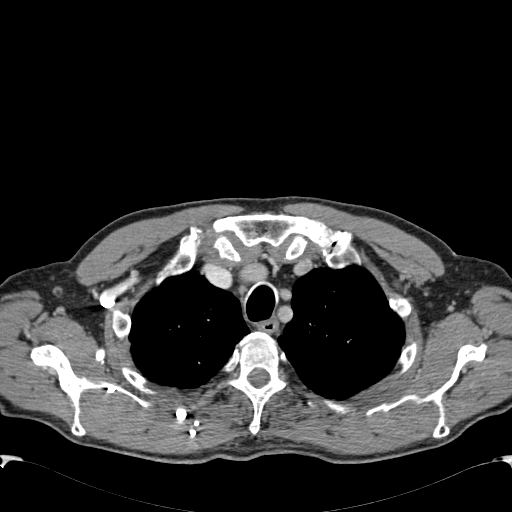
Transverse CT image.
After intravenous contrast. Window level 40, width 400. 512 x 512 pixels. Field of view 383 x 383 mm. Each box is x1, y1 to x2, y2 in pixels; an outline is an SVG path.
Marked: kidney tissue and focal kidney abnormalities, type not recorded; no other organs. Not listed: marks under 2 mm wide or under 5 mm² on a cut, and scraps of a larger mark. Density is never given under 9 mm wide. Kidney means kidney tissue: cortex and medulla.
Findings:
The slice lies above the level of the kidneys, by about 22 cm; no kidney tissue is cut.